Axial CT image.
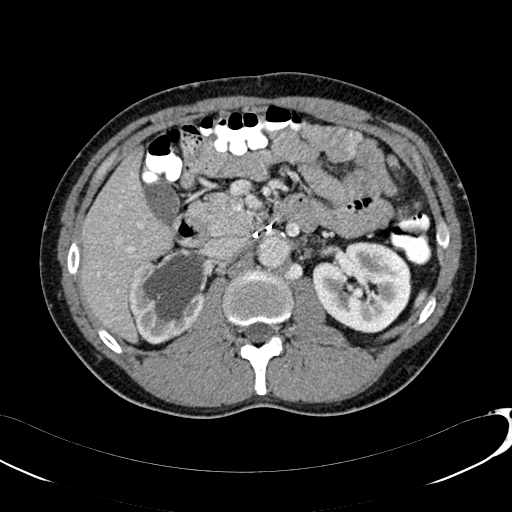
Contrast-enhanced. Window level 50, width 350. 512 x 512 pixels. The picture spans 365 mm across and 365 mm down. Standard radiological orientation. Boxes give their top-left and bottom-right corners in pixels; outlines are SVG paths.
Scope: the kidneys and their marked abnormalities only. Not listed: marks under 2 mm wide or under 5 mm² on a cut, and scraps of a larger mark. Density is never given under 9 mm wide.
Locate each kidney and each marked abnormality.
Right kidney tissue: outline M146 262H150L152 264V268L145 282L144 288L145 291L151 297H154L157 300V308L165 317L171 318L177 315L194 297L201 296L203 294L204 297L203 309L188 328L182 333L159 344H152V342H147L149 340L145 338L141 333L138 327V322L131 308L132 276L139 266Z. Left kidney tissue: outline M356 243L386 245L392 251L396 252L399 257L403 258L408 268L410 269L411 293L410 297L408 298V302L405 305L403 311L396 318V320L390 325H388L382 331H359L342 324L340 321L332 317L325 310L320 298L317 295L316 286L314 285V269L320 264H332L338 267L346 278L345 289L350 295H352L353 293L355 295L356 293H362V298L365 299L368 296V292L376 293L377 287L373 285V283L370 280L363 278H367V277H353L349 267L347 270V262L345 258L346 250L348 249L349 245Z, at the level of its mid portion.
No focal abnormality is marked in either kidney on this image.